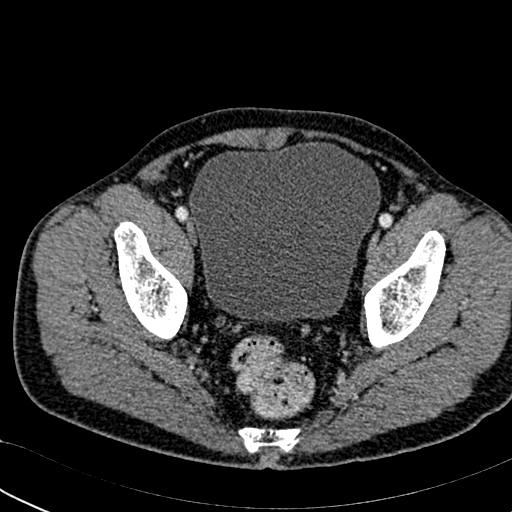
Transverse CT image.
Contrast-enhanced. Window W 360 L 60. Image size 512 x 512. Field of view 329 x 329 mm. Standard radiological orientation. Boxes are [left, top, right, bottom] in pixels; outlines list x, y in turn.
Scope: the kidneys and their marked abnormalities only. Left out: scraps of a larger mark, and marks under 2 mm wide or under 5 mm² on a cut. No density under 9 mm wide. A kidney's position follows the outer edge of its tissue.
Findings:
The slice lies below the level of the kidney, by about 14 cm; no kidney tissue is cut.